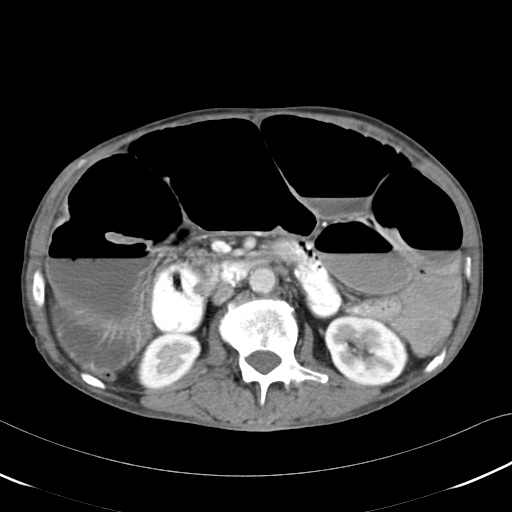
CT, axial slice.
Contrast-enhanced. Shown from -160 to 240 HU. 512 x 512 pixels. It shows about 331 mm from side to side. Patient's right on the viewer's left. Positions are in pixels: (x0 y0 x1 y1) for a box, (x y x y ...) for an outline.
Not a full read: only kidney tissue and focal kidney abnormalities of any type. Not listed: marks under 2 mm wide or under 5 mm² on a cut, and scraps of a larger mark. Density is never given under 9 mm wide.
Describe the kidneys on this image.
Right kidney tissue: (139 332 202 390); the slice crosses its lower third. The left renal parenchyma is at (324 315 409 387); the slice crosses its lower third.
No focal abnormality is marked in either kidney on this image.